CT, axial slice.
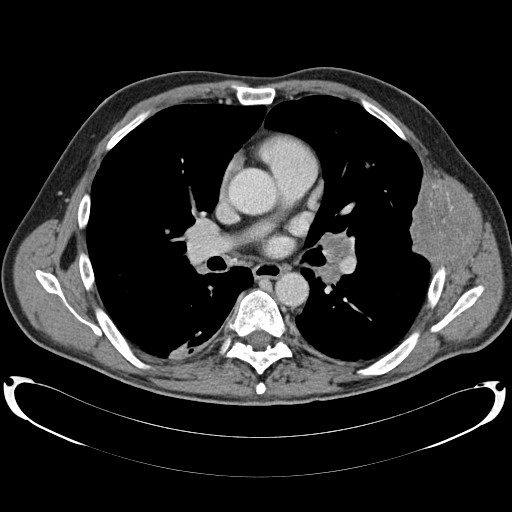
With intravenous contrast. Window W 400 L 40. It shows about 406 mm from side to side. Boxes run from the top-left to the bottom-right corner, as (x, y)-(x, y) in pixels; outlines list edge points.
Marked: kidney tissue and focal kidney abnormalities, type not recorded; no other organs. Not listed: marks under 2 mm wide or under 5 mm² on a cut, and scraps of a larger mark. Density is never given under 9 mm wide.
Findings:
No kidney is on this slice, which lies about 15 cm above the level of the kidneys.